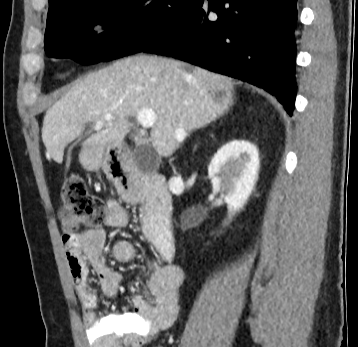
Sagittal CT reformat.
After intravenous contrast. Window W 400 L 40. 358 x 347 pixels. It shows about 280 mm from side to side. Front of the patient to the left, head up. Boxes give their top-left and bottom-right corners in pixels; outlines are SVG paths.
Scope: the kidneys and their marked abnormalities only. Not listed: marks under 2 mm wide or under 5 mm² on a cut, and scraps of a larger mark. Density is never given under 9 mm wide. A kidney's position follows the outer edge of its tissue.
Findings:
The right renal parenchyma is at x1=207 y1=137 x2=261 y2=213.
The right kidney shows no marked abnormality here.